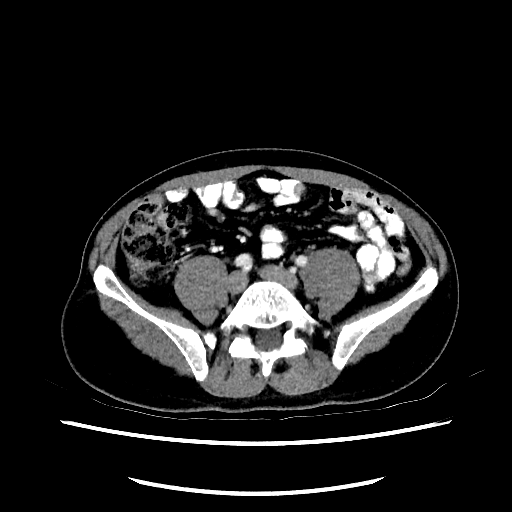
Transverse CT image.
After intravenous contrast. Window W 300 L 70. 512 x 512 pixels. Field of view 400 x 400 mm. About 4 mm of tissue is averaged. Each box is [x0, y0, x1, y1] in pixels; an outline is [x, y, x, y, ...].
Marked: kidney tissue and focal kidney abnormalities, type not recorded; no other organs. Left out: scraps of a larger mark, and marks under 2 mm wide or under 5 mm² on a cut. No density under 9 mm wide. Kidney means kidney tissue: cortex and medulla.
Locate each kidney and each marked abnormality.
The slice lies below the level of the kidneys, by about 6 cm; no kidney tissue is cut.